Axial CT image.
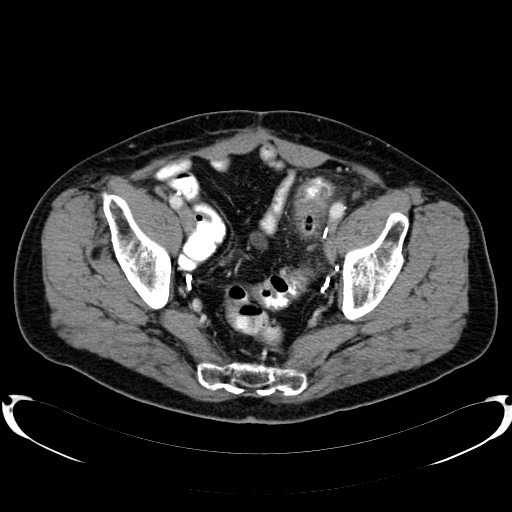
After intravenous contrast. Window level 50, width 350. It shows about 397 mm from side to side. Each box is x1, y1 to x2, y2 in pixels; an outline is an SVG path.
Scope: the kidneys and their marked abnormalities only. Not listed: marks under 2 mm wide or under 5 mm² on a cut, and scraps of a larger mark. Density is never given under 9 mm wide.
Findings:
This slice is about 12 cm below the level of the kidneys and shows no kidney.